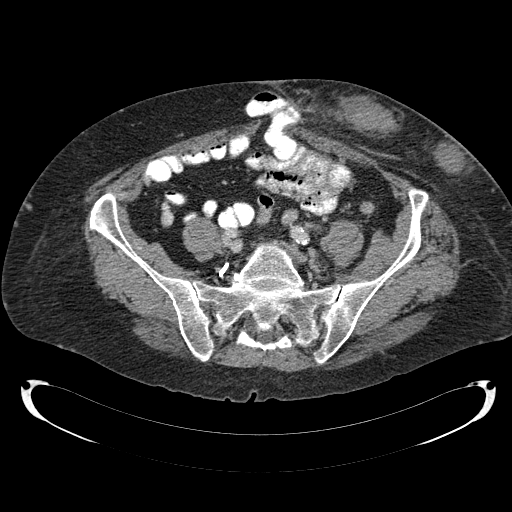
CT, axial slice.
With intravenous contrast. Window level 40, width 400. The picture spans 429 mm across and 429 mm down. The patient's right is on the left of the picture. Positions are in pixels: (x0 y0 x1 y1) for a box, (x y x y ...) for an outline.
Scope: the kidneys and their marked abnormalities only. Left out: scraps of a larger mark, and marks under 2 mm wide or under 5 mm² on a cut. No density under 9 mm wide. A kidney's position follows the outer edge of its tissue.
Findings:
This slice is roughly 8 cm below the level of the kidney and shows no kidney.